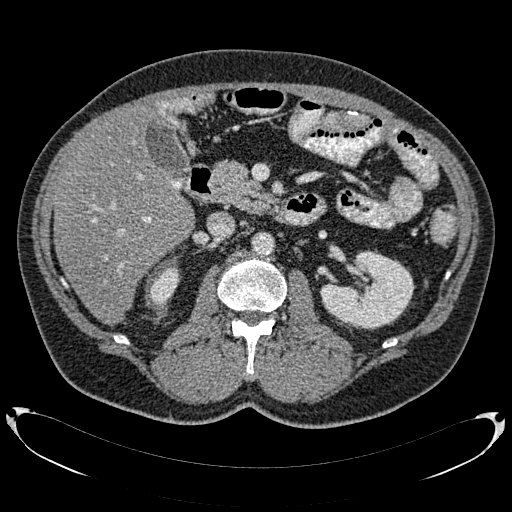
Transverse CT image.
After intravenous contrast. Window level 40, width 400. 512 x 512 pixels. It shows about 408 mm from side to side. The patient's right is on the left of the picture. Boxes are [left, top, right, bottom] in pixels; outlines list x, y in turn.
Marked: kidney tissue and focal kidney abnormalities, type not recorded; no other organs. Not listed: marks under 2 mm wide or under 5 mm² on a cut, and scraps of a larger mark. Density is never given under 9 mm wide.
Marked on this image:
The right renal parenchyma is at [147, 265, 180, 304]; the slice crosses its upper pole. Left kidney [319, 250, 415, 330], at the level of its mid portion.
No focal lesion is recorded in either kidney on this cut.